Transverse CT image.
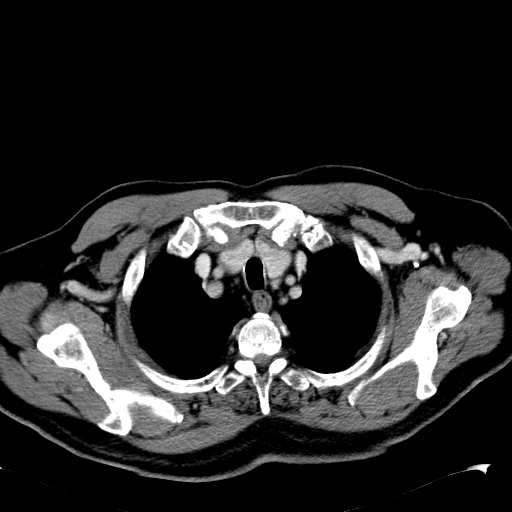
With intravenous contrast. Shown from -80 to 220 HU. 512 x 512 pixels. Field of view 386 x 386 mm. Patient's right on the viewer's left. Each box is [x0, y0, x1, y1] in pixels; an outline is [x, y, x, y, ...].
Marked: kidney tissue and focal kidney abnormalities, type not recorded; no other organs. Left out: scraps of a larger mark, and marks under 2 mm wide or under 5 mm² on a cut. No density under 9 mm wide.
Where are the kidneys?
The slice lies above the level of the kidney, by roughly 28 cm; no kidney tissue is cut.
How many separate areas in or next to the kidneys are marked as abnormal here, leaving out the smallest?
None.